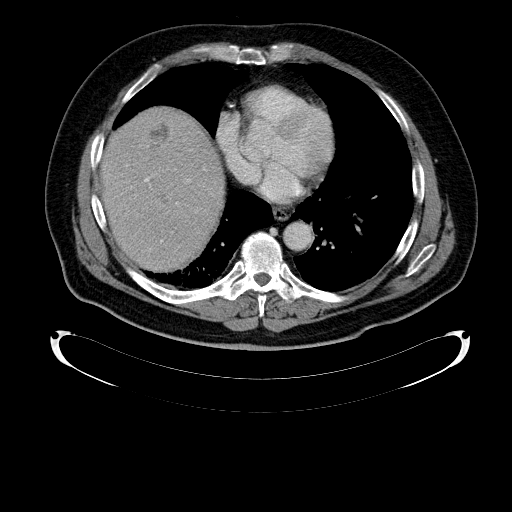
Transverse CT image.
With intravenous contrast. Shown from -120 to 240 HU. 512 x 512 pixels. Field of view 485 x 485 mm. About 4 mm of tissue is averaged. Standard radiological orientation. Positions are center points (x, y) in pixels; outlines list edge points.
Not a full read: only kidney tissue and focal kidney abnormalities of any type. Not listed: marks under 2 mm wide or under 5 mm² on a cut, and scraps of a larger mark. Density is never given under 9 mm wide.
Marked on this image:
This slice is roughly 9 cm above the level of the kidneys and shows no kidney.